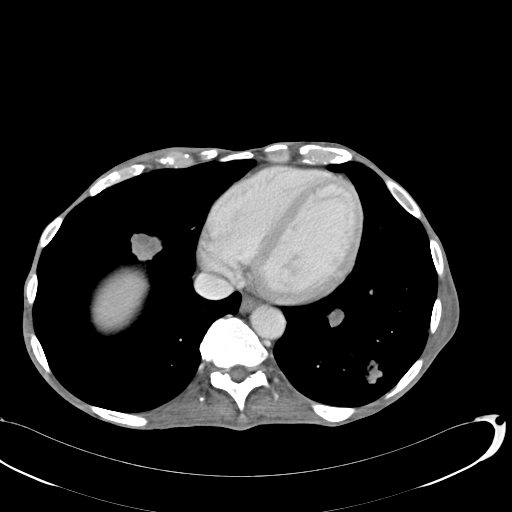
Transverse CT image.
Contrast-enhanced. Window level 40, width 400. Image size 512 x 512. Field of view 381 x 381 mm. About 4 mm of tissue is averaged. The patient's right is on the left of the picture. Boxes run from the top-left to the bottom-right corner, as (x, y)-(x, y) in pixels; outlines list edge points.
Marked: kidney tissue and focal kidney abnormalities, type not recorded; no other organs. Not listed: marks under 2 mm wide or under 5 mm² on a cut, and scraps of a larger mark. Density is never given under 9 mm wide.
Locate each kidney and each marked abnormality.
This slice is about 11 cm above the level of the kidney and shows no kidney.